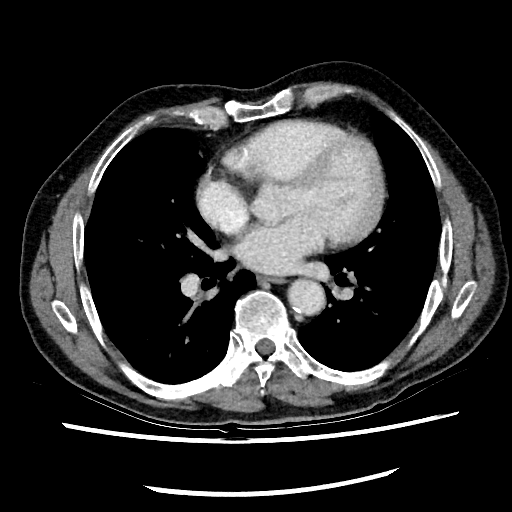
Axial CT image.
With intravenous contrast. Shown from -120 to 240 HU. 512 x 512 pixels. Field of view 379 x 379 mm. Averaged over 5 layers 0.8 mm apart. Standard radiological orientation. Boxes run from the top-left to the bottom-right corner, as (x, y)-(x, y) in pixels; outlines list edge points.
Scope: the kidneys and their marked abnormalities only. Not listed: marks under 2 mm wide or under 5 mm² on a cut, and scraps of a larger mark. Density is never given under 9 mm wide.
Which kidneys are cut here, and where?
No kidney is on this slice, which lies roughly 13 cm above the level of the kidneys.
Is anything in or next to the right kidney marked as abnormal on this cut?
No.
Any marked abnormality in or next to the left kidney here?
No.